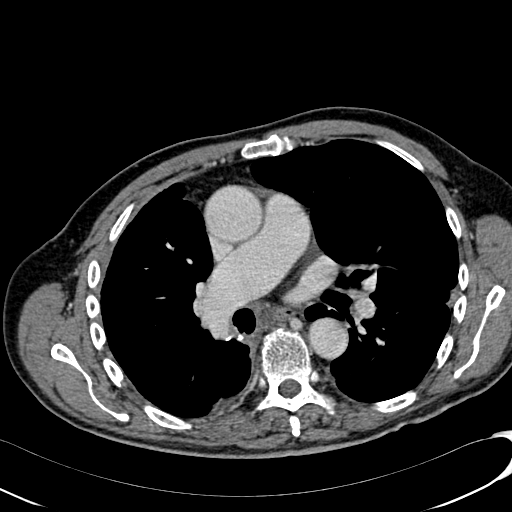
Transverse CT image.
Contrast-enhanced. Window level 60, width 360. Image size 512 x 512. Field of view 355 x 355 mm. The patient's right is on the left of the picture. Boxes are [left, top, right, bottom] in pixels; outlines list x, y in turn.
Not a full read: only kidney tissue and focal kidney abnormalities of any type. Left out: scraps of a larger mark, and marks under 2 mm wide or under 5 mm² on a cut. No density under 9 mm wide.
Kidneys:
No kidney is on this slice, which lies roughly 14 cm above the level of the kidneys.